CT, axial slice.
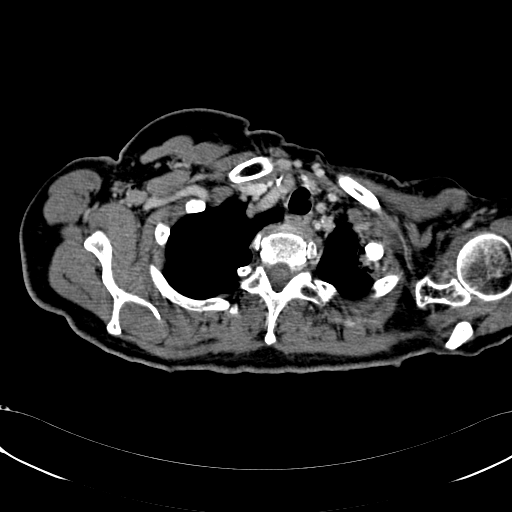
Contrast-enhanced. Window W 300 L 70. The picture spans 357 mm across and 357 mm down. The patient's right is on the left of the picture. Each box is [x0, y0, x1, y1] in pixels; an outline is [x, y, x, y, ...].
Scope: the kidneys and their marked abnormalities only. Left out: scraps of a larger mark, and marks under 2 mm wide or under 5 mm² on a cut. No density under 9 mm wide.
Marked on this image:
The slice lies above the level of the kidneys, by about 26 cm; no kidney tissue is cut.